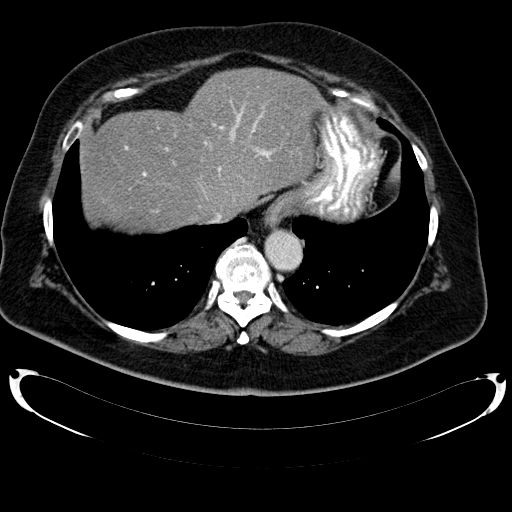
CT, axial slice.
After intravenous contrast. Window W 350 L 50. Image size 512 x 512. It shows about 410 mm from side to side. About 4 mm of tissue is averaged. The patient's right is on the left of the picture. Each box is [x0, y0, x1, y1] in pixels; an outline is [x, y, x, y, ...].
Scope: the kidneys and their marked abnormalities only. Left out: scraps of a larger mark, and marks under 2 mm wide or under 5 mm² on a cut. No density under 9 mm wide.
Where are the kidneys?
No kidney is on this slice, which lies about 8 cm above the level of the kidney.
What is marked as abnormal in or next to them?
None.